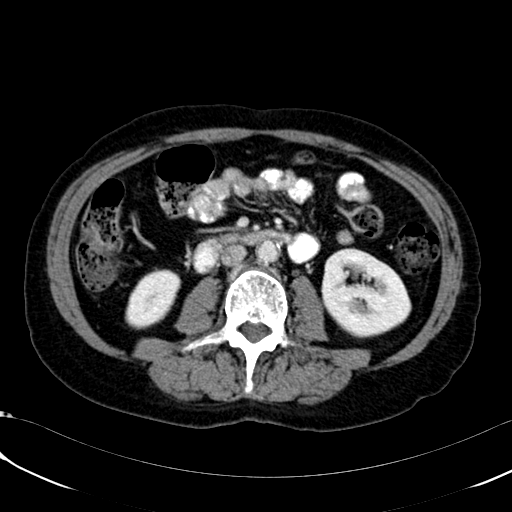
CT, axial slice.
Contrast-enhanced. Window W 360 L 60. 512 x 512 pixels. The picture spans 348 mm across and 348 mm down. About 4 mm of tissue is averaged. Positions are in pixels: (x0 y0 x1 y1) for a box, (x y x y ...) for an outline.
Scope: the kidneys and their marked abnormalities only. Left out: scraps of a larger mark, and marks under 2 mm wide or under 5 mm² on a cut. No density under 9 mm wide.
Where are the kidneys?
Right kidney tissue: (124 269 182 330), cut through its lower pole. The left renal parenchyma is at (320 246 413 337).
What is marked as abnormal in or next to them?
No focal abnormality is marked in either kidney on this image.